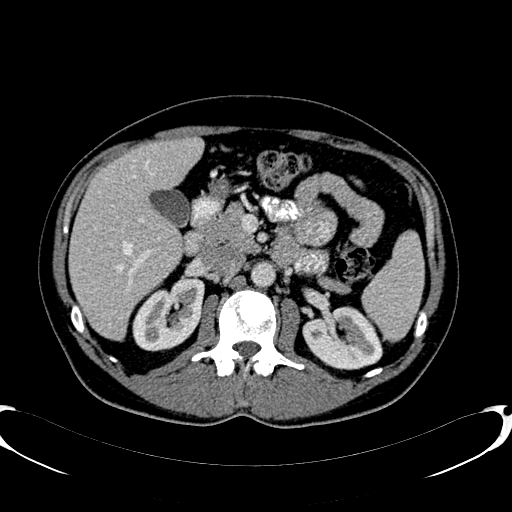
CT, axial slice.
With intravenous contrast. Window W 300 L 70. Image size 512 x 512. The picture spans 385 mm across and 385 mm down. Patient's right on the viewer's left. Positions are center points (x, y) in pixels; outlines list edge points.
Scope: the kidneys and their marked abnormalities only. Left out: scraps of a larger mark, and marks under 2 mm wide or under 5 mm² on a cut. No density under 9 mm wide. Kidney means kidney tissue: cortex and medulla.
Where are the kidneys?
Right kidney tissue: outline (183, 279) (197, 279) (202, 281) (205, 286) (205, 295) (203, 298) (200, 321) (194, 332) (186, 340) (173, 348) (161, 349) (157, 351) (147, 351) (137, 345) (140, 344) (137, 342) (134, 335) (134, 323) (136, 316) (142, 305) (156, 292) (161, 290) (169, 290). Left kidney tissue: outline (340, 308) (354, 308) (366, 319) (375, 332) (381, 347) (382, 354) (378, 362) (357, 369) (335, 368) (323, 363) (309, 349) (306, 340) (304, 339) (303, 325) (310, 320) (322, 318) (332, 319) (325, 321) (328, 324) (329, 333) (332, 339) (334, 341) (337, 341) (335, 343) (336, 343) (352, 343) (348, 343) (348, 336) (342, 326) (332, 316) (335, 311).
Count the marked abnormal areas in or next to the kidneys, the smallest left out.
None.
No focal abnormality is marked in either kidney on this image.